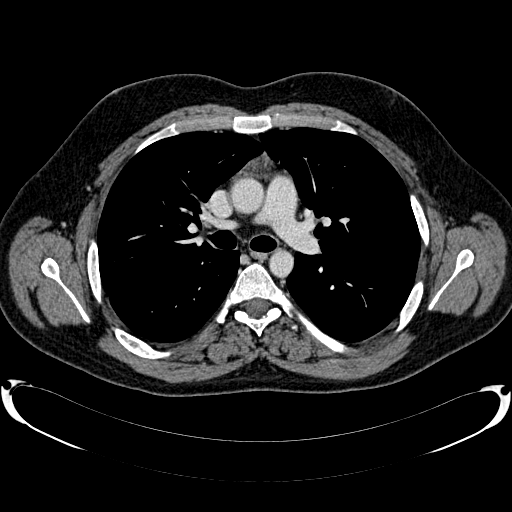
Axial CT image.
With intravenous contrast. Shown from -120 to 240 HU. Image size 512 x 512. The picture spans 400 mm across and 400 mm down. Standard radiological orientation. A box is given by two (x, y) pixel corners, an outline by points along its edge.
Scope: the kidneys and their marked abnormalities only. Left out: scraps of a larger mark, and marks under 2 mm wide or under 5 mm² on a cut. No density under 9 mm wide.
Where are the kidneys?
This slice is roughly 18 cm above the level of the kidneys and shows no kidney.
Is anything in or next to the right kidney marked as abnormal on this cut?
No.
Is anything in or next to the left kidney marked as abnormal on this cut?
No.